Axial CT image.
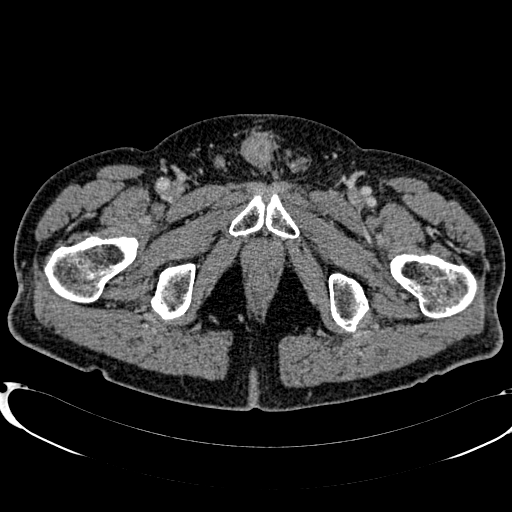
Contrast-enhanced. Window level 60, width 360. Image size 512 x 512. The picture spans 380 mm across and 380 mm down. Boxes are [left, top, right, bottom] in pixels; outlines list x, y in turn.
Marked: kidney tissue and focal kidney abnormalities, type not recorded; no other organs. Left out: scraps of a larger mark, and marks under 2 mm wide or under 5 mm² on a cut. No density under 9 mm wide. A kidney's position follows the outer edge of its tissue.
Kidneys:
No kidney is on this slice, which lies roughly 18 cm below the level of the kidney.